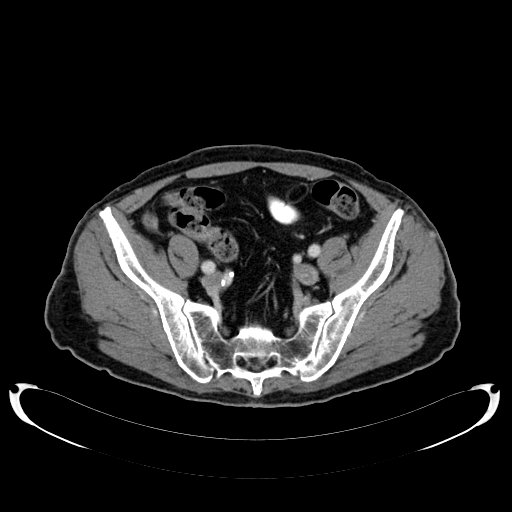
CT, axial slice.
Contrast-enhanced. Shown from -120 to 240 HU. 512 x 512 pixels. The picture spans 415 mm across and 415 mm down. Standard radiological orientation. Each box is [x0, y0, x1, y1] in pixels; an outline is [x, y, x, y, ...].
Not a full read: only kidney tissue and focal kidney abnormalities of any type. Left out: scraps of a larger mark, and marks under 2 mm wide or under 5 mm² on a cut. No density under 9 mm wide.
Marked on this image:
No kidney is on this slice, which lies roughly 10 cm below the level of the kidneys.